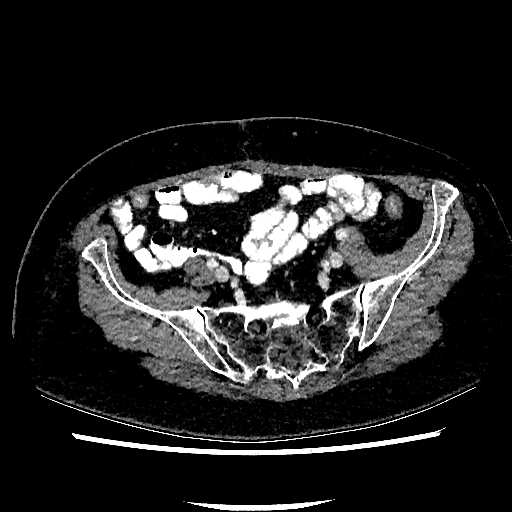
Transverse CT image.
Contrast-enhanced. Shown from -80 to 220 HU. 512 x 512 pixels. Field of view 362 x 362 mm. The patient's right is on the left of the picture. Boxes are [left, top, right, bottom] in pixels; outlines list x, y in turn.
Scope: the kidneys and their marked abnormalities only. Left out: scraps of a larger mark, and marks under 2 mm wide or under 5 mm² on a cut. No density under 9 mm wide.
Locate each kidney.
No kidney is on this slice, which lies roughly 7 cm below the level of the kidneys.
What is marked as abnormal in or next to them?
None.